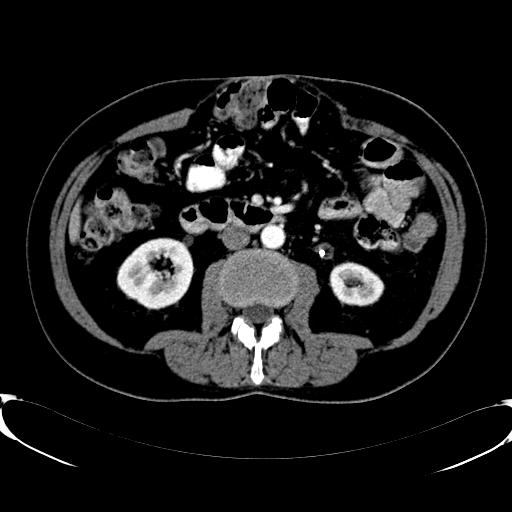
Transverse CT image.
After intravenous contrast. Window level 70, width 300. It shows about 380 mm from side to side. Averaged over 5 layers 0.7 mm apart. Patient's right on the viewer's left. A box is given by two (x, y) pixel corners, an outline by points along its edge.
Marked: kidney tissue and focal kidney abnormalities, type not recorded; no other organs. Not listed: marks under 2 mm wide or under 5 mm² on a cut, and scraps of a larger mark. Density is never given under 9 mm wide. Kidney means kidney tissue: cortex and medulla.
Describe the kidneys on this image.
Right kidney (115, 236)-(196, 311). Left kidney (328, 260)-(386, 308), cut through its lower pole.
No abnormality is recorded in either kidney on this cut.